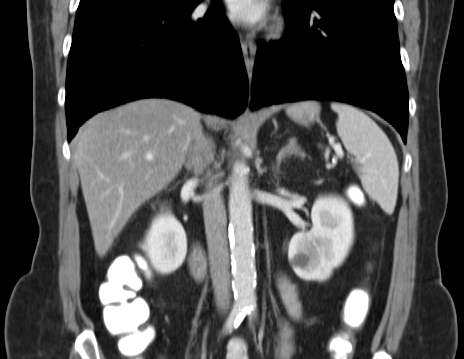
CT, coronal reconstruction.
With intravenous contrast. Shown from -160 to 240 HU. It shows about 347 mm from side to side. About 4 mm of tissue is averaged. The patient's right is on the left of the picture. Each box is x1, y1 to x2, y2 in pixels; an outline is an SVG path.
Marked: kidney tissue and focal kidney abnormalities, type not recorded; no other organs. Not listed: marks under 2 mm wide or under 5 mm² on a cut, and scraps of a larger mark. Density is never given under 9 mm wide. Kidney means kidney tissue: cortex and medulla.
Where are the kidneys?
Right kidney tissue: outline M164 212L173 213L182 225L187 237L186 258L183 264L177 270L170 274H160L151 264L149 256L146 252V237L151 229V225L153 221L156 219L157 215Z. Left kidney tissue: outline M330 195H337L345 199L352 213V247L346 256L343 264L326 280L322 282L305 281L295 273L293 267H306L310 259L309 258L306 255L302 254L301 252H298L290 260L288 256V248L292 240V237L295 233L307 232L311 229V209L315 201L321 196Z.
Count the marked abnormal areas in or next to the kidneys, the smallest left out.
One.
- Abnormality of the left kidney, medial lower third, 16 x 13 mm, at x1=288 y1=250 x2=311 y2=269; mean about 20 HU, hypodense to the adjacent parenchyma (125 HU).
The right kidney shows no marked abnormality here.